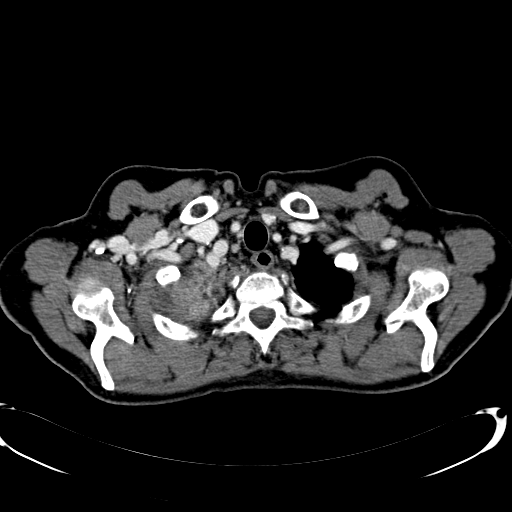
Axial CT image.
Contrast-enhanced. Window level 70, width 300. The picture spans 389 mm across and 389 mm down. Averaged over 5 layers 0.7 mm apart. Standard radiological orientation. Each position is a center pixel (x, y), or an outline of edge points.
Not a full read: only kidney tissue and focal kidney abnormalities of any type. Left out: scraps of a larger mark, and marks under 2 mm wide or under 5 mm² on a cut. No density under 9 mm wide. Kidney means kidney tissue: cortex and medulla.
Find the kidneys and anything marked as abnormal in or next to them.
This slice is about 26 cm above the level of the kidney and shows no kidney.